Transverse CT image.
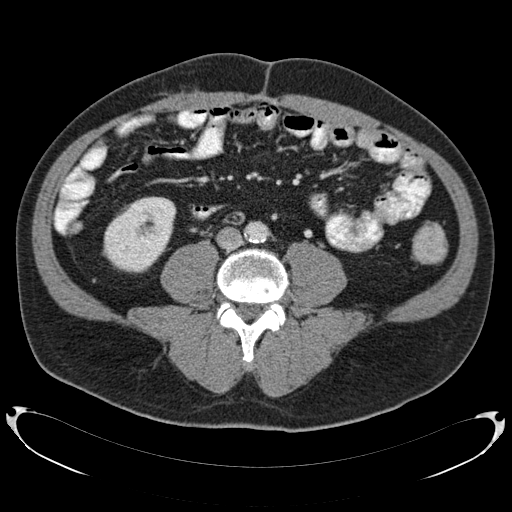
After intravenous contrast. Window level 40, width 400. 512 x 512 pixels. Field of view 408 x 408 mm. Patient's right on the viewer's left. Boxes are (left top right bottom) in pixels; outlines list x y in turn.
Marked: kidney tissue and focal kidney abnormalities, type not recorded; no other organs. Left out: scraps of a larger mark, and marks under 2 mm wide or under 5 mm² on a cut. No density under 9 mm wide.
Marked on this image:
Right kidney tissue: outline (152 197 167 199 170 202 172 202 172 204 176 207 176 216 174 217 171 237 169 238 167 245 164 248 161 255 147 270 143 272 134 272 120 269 119 267 113 264 112 261 109 259 107 253 105 252 105 232 107 231 110 223 115 218 122 215 134 202 141 200 143 198); the slice crosses its lower pole. No left kidney on this image.
The right kidney shows no marked focal lesion here.